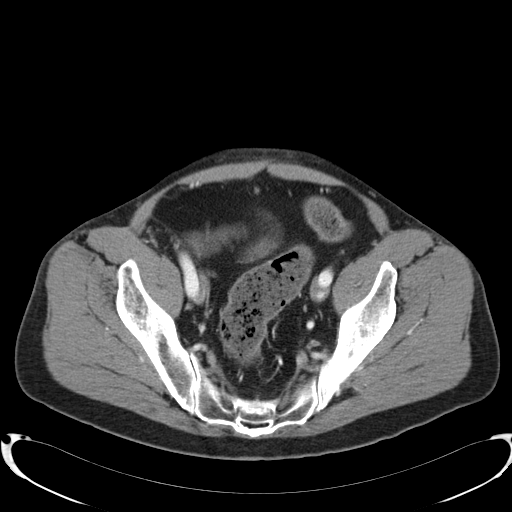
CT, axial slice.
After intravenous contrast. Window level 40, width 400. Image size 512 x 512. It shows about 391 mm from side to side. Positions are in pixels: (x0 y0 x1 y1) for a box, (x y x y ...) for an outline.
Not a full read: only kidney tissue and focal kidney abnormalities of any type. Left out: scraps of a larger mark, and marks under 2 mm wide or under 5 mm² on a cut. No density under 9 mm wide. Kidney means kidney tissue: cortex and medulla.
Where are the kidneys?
The slice lies below the level of the kidney, by roughly 11 cm; no kidney tissue is cut.
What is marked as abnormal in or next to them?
None.